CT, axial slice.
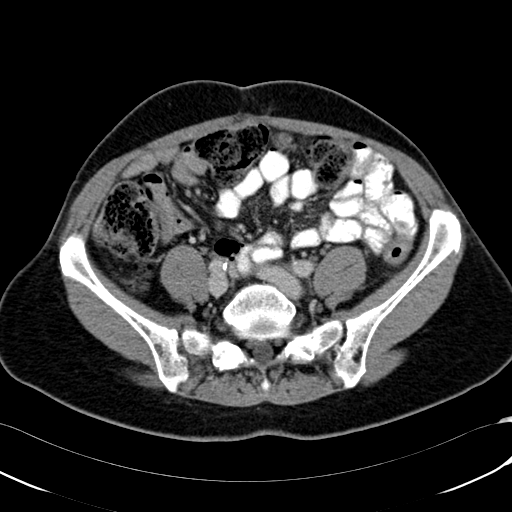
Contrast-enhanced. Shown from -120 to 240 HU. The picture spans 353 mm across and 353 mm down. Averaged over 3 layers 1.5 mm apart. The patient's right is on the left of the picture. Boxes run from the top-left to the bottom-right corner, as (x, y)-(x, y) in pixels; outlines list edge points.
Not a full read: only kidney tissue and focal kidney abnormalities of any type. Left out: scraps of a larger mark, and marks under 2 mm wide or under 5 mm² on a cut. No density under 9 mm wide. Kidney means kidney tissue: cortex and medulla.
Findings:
The slice lies below the level of the kidneys, by about 5 cm; no kidney tissue is cut.